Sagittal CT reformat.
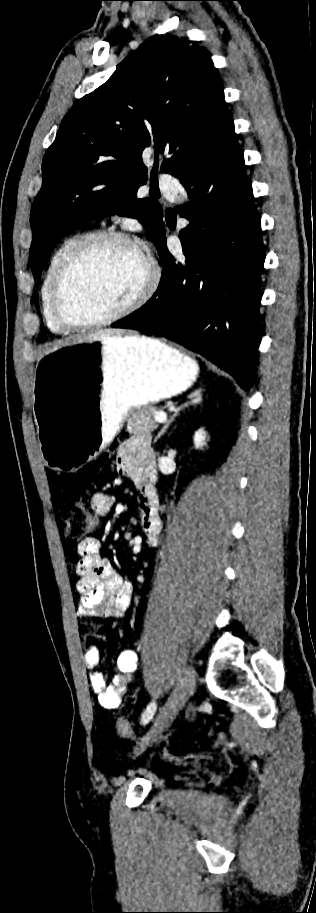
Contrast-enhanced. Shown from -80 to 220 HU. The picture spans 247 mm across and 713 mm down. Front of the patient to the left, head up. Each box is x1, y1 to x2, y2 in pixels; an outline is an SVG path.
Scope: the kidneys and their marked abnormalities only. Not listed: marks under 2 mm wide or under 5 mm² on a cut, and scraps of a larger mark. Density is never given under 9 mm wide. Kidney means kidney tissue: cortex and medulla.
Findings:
Left kidney tissue: outline M199 428H206L209 430L208 445L204 448H198L194 445L193 438L196 431Z.
No focal abnormality is recorded in the left kidney on this cut.